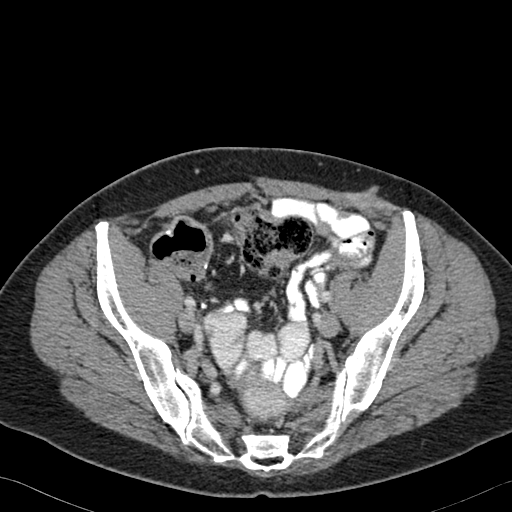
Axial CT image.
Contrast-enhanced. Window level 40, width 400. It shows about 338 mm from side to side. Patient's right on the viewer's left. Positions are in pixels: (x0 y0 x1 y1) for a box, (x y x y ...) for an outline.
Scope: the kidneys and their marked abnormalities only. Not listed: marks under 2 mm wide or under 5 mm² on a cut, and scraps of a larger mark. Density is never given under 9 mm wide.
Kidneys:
This slice is about 9 cm below the level of the kidneys and shows no kidney.